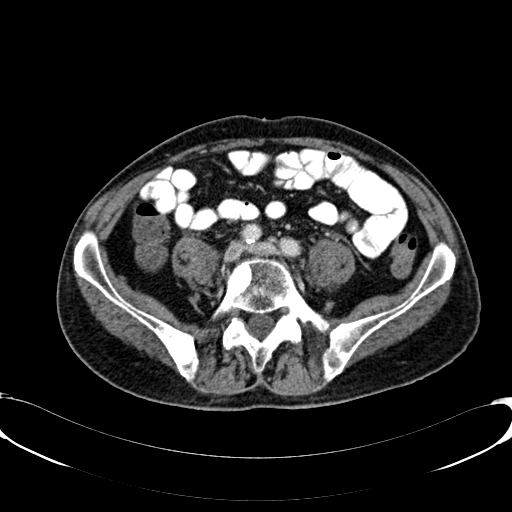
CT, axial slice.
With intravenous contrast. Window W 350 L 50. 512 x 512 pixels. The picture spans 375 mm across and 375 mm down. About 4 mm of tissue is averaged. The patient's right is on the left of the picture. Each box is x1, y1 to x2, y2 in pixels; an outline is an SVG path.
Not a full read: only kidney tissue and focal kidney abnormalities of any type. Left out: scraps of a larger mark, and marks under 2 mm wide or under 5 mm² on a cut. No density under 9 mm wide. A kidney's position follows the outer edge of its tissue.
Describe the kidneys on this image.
This slice is about 5 cm below the level of the kidneys and shows no kidney.